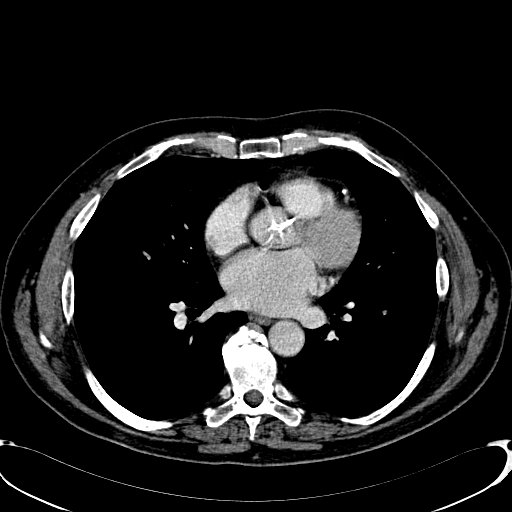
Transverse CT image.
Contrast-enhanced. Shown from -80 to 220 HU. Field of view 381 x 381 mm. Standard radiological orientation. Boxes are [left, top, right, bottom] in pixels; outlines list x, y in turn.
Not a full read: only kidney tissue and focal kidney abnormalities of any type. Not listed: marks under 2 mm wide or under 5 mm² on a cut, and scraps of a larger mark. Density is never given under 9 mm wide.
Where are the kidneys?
The slice lies above the level of the kidneys, by roughly 14 cm; no kidney tissue is cut.
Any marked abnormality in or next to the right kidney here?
No.
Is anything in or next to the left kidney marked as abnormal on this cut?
No.